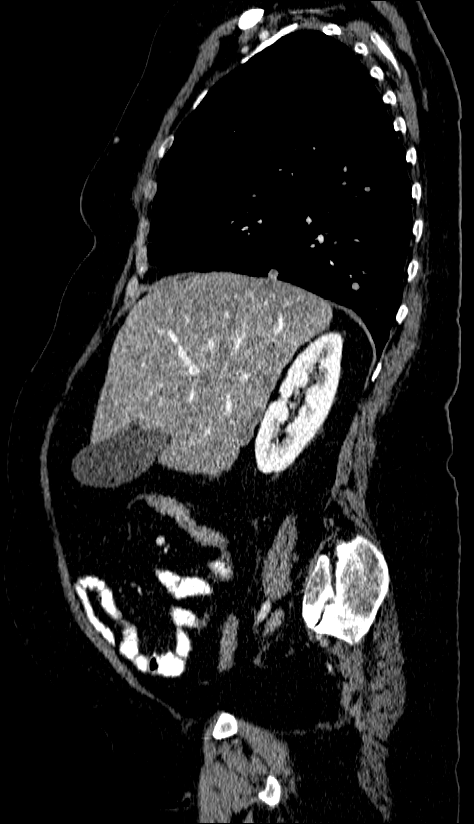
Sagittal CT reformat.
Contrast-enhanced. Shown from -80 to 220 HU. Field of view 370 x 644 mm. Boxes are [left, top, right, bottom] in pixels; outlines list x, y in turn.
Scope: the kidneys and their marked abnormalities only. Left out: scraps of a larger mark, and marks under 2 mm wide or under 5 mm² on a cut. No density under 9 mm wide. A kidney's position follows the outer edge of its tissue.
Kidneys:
Right kidney tissue: outline [327, 332, 336, 332, 340, 334, 343, 338, 343, 349, 340, 364, 340, 378, 337, 391, 335, 393, 334, 403, 329, 412, 329, 415, 326, 418, 323, 426, 320, 428, 319, 432, 307, 443, 307, 445, 302, 450, 300, 455, 294, 460, 288, 468, 282, 472, 273, 472, 271, 474, 265, 474, 261, 472, 257, 466, 255, 445, 257, 434, 267, 412, 267, 409, 274, 401, 285, 400, 287, 415, 285, 420, 279, 425, 275, 435, 275, 438, 281, 442, 287, 436, 287, 428, 298, 417, 300, 409, 306, 402, 308, 392, 316, 384, 317, 377, 319, 375, 319, 366, 317, 365, 314, 370, 314, 374, 310, 374, 308, 376, 308, 382, 305, 386, 293, 390, 288, 397, 284, 397, 281, 393, 281, 386, 287, 379, 293, 363, 311, 344, 313, 344, 320, 336, 323, 336].
No focal abnormality is marked in the right kidney on this image.